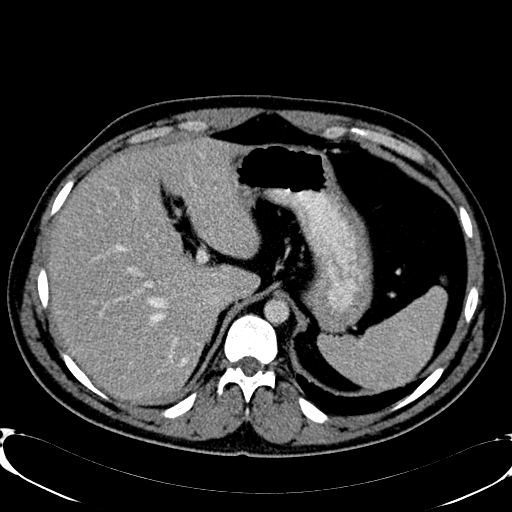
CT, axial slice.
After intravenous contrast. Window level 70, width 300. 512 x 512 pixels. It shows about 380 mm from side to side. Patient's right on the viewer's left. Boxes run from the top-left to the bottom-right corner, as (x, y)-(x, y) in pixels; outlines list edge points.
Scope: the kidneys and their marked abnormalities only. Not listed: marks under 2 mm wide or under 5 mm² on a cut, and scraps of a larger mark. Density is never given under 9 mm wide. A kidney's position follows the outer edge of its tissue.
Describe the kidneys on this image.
This slice is less than 3 cm above the level of the kidneys and shows no kidney.